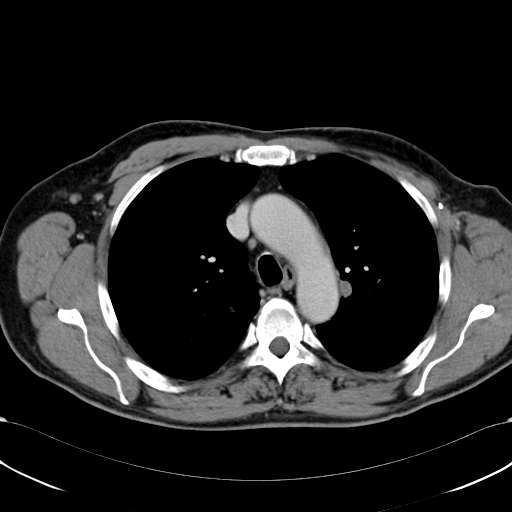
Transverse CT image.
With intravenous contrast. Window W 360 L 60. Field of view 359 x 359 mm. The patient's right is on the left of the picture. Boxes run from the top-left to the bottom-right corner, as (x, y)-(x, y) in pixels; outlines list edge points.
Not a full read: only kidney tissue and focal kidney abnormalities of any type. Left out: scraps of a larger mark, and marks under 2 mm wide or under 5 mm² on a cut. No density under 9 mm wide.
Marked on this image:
This slice is about 21 cm above the level of the kidneys and shows no kidney.